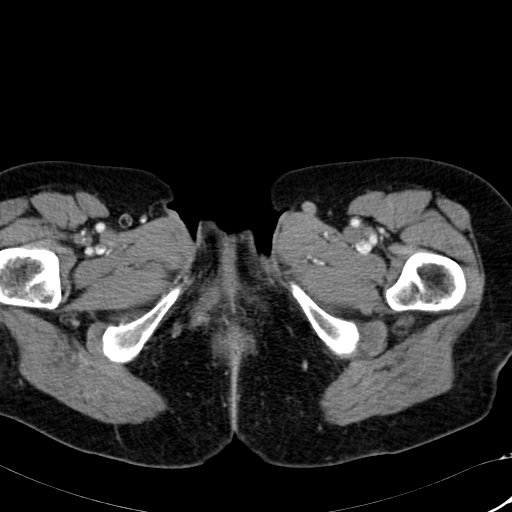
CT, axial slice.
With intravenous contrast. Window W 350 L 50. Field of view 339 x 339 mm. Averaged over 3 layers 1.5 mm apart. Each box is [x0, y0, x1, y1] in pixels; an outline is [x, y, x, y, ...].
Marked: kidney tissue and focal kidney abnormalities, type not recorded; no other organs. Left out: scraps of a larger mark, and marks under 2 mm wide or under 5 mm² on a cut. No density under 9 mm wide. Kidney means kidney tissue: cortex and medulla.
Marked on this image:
This slice is roughly 23 cm below the level of the kidney and shows no kidney.